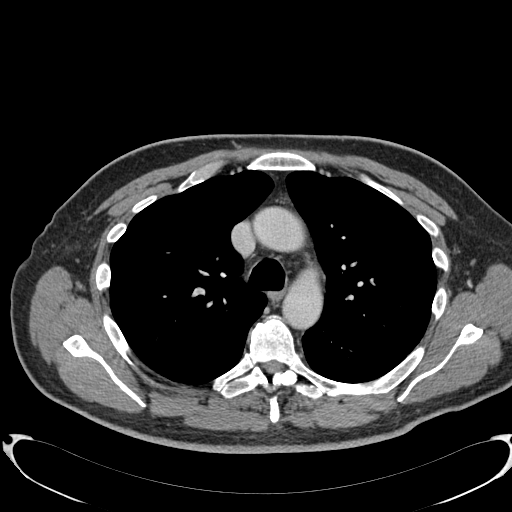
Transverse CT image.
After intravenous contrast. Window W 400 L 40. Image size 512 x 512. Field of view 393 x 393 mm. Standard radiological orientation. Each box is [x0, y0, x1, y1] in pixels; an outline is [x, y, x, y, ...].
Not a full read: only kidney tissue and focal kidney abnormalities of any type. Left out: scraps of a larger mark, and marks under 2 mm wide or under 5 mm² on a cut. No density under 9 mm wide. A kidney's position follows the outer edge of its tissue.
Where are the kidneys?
This slice is roughly 21 cm above the level of the kidneys and shows no kidney.
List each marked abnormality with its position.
None.